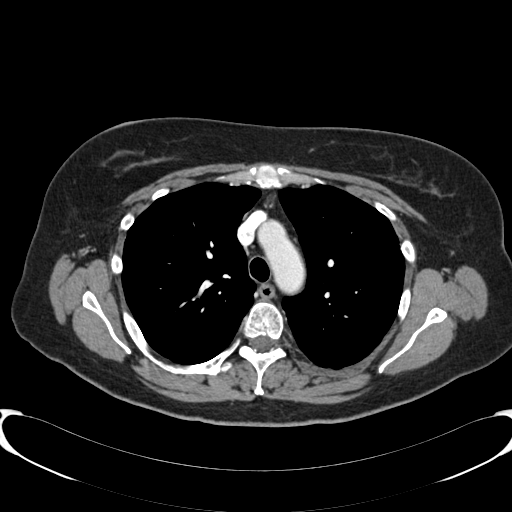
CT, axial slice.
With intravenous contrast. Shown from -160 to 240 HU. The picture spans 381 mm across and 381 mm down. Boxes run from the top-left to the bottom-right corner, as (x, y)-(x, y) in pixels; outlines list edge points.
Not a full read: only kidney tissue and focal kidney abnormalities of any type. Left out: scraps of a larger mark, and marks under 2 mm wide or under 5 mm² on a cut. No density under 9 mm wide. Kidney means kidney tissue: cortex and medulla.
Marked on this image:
This slice is about 21 cm above the level of the kidneys and shows no kidney.